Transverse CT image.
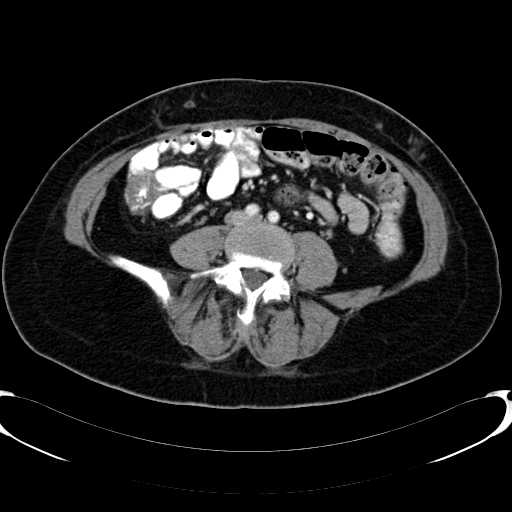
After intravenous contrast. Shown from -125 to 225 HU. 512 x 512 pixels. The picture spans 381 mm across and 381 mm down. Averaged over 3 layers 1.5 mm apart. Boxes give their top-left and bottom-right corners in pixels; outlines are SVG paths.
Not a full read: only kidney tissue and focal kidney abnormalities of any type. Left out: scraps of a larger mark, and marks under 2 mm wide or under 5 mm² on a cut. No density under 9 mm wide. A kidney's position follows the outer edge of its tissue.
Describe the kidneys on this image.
The slice lies below the level of the kidneys, by less than 3 cm; no kidney tissue is cut.